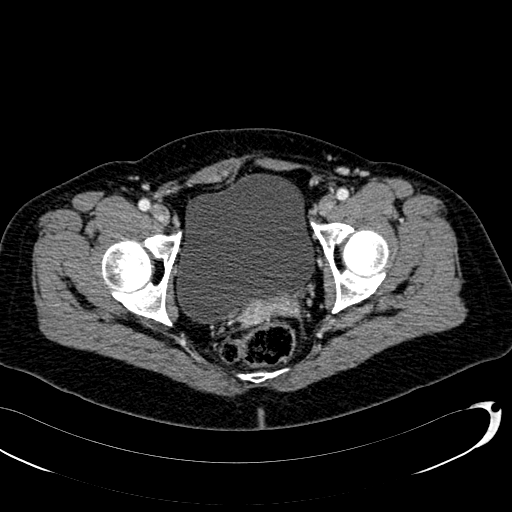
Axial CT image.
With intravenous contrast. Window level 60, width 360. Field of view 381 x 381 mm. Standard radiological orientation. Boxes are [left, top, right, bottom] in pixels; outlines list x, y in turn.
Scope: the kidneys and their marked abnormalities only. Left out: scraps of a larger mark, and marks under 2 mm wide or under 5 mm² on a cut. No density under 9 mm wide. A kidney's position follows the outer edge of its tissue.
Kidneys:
The slice lies below the level of the kidneys, by roughly 14 cm; no kidney tissue is cut.